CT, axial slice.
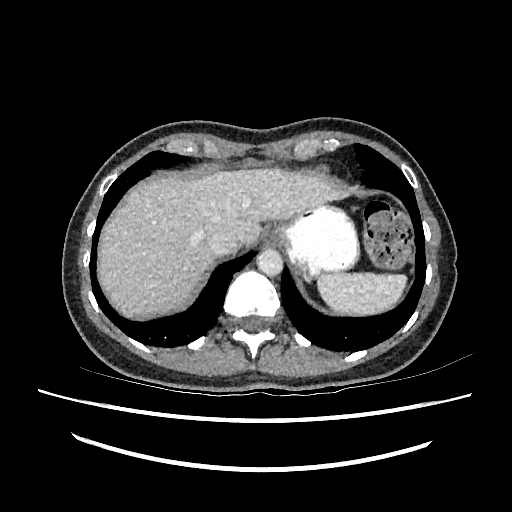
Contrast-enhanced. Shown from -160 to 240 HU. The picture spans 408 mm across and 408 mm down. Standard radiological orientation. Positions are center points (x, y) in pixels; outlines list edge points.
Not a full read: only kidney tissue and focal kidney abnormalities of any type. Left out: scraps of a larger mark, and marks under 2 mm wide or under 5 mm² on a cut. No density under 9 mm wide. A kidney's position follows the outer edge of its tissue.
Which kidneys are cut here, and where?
The slice lies above the level of the kidneys, by less than 3 cm; no kidney tissue is cut.
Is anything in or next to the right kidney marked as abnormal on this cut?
No.
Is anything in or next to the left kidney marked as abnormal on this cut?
No.